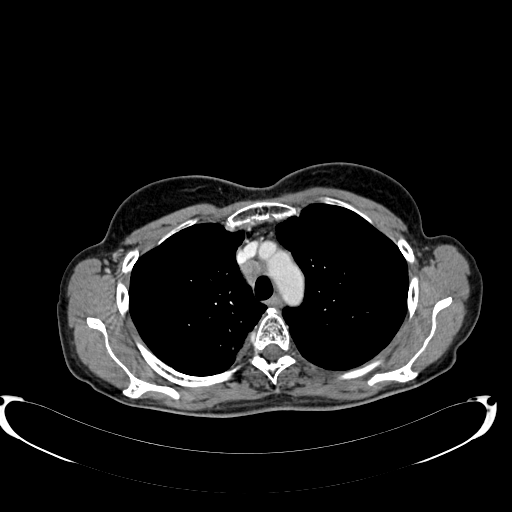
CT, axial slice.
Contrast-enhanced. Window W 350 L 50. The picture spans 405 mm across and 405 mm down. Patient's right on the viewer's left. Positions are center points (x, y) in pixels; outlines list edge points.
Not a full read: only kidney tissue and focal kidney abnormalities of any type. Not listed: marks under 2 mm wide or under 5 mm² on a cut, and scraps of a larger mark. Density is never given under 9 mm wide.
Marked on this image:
This slice is roughly 20 cm above the level of the kidney and shows no kidney.